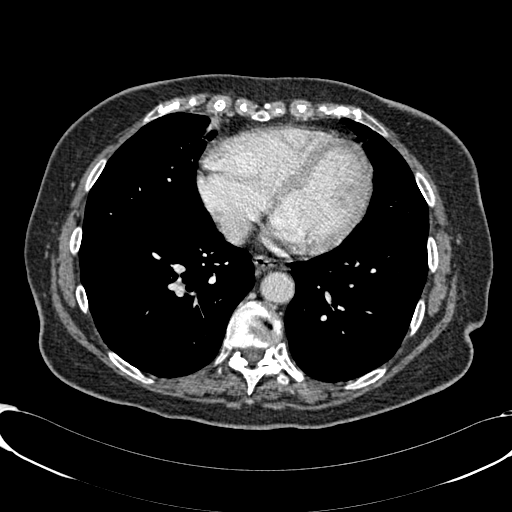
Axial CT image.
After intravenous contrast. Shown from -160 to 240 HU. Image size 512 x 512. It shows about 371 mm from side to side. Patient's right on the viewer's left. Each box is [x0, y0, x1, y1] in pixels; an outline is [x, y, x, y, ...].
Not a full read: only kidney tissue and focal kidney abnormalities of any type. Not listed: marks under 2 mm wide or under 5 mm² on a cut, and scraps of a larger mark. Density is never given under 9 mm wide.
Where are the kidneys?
No kidney is on this slice, which lies about 6 cm above the level of the kidneys.
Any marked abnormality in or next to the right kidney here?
No.
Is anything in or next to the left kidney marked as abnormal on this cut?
No.